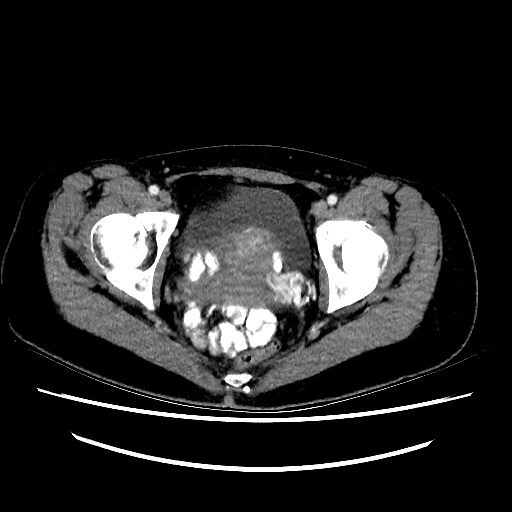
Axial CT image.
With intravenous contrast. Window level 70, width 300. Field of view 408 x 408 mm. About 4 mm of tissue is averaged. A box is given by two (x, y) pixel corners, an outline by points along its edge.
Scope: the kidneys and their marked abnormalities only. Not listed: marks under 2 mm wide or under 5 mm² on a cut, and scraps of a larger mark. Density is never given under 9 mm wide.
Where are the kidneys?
This slice is about 18 cm below the level of the kidneys and shows no kidney.
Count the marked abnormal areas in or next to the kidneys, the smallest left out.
None.